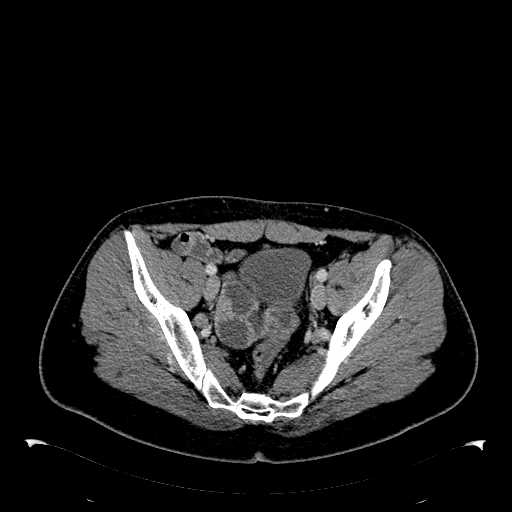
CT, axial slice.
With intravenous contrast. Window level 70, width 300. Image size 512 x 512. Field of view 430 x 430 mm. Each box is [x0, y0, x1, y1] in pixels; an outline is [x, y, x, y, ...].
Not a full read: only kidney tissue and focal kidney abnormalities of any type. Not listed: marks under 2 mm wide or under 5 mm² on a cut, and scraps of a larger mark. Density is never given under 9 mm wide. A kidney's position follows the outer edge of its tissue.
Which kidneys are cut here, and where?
No kidney is on this slice, which lies about 15 cm below the level of the kidneys.
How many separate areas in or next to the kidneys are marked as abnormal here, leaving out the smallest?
None.